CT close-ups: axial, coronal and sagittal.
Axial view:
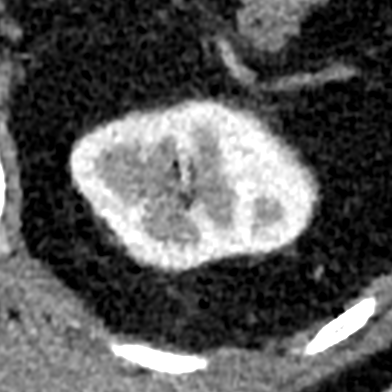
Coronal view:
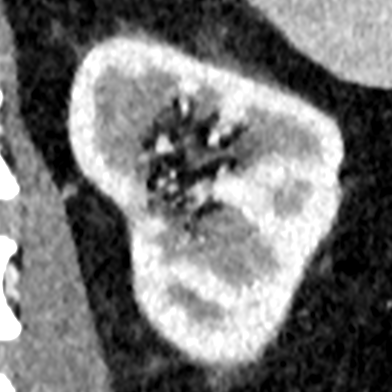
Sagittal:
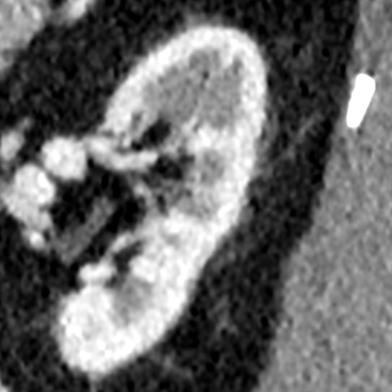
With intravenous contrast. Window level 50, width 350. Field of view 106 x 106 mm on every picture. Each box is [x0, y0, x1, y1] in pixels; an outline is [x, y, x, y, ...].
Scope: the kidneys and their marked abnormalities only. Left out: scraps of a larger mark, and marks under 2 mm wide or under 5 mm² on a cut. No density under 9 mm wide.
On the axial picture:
Left kidney tissue: [68, 97, 316, 273]; the slice crosses its upper third.
No abnormality is recorded in the left kidney on this cut.
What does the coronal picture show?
The left renal parenchyma is at [67, 31, 345, 372].
No abnormality is recorded in the left kidney on this cut.
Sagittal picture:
The left renal parenchyma is at [50, 17, 270, 383].
No abnormality is recorded in the left kidney on this cut.